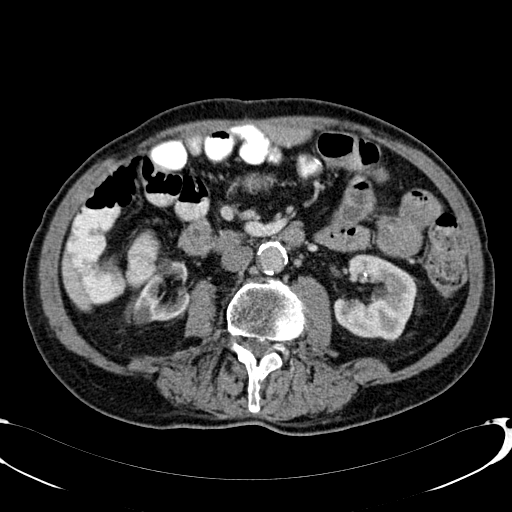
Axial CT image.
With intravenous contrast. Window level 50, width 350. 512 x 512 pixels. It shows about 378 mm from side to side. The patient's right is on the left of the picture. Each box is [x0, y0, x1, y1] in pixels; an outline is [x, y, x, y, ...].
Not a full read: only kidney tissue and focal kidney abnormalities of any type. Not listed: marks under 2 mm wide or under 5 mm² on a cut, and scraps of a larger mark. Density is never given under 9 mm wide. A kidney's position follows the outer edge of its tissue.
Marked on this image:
Right kidney tissue: outline [172, 262, 179, 262, 183, 264, 186, 269, 187, 281, 183, 282, 179, 276, 168, 278, 161, 287, 160, 295, 167, 301, 174, 301, 184, 293, 188, 294, 189, 303, 180, 314, 171, 319, 151, 321, 152, 311, 149, 307, 141, 306, 135, 311, 134, 308, 155, 271, 160, 276, 165, 275, 172, 269]. Left kidney [332, 253, 418, 342], cut through its middle third.
The right kidney has a focal lesion of 1.6 x 1.3 cm, posterolateral part, at [133, 305, 153, 326]; about 20 HU inside, lower than the kidney tissue beside it (about 110 HU). Focal lesion of the right kidney, anterior part, 1.5 x 1.2 cm, at [155, 257, 173, 277]; attenuation near 10 HU, close to water in density, hypodense to the adjacent parenchyma (55 HU).
No focal lesion is recorded in the left kidney on this cut.
Summary: two marked focal lesions.